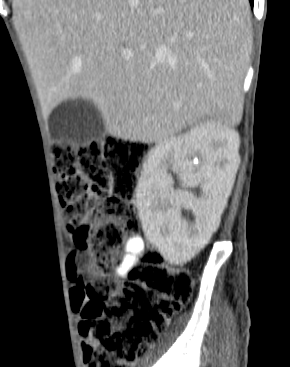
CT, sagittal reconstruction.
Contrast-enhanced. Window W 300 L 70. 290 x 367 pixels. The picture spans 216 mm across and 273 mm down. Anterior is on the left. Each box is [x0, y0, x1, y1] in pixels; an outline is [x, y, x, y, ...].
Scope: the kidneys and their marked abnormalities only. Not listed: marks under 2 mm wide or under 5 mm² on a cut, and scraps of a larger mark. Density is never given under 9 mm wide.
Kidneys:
The right renal parenchyma is at [133, 119, 242, 266].
No focal abnormality is marked in the right kidney on this image.